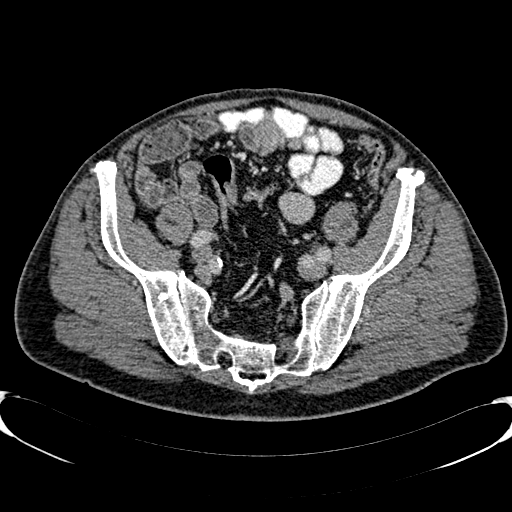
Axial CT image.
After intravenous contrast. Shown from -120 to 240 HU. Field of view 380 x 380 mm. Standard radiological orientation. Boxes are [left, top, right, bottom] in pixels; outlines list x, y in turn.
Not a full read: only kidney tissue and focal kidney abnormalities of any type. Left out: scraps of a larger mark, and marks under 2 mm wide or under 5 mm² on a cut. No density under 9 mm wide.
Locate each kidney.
The slice lies below the level of the kidneys, by about 8 cm; no kidney tissue is cut.
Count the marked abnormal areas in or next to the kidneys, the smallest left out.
None.